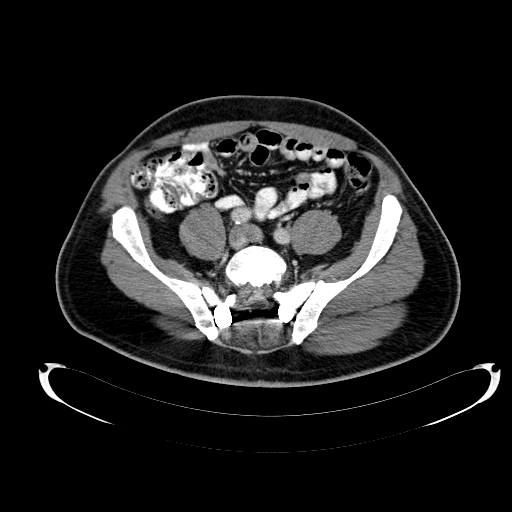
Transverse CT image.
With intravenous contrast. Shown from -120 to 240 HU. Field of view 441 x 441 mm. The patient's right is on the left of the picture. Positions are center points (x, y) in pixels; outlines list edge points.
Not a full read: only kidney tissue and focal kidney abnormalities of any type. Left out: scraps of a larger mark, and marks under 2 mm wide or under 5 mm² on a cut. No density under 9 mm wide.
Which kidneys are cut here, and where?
No kidney is on this slice, which lies about 6 cm below the level of the kidneys.
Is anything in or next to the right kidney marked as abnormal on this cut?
No.
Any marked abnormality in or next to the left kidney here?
No.